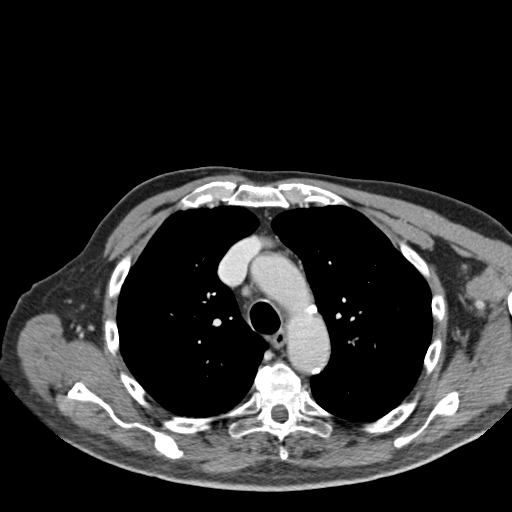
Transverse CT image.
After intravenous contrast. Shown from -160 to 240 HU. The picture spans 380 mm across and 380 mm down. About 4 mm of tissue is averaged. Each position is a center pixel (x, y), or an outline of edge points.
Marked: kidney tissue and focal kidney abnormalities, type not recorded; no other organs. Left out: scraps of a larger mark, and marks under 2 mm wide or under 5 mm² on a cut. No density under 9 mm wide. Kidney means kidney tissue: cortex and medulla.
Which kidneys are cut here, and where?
No kidney is on this slice, which lies about 20 cm above the level of the kidney.
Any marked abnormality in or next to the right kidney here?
No.
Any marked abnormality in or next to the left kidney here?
No.